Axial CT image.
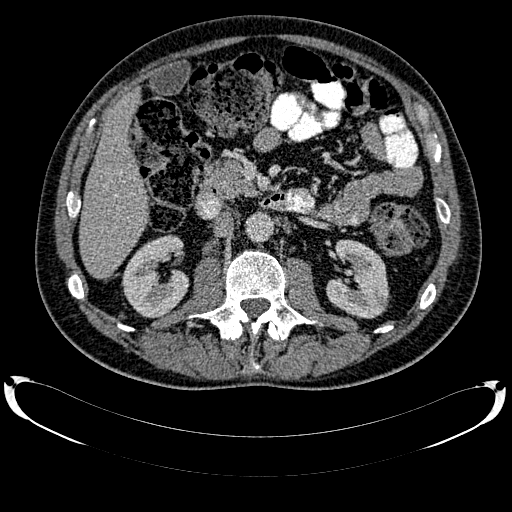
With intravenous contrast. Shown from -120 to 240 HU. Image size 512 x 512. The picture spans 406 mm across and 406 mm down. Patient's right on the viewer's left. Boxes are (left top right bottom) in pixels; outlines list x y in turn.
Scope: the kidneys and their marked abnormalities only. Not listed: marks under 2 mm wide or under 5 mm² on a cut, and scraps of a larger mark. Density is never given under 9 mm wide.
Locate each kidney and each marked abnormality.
The right renal parenchyma is at (122 234 192 319), at the level of its mid portion. Left kidney (324 238 391 320); the slice crosses its mid portion.
No focal lesion is recorded in either kidney on this cut.